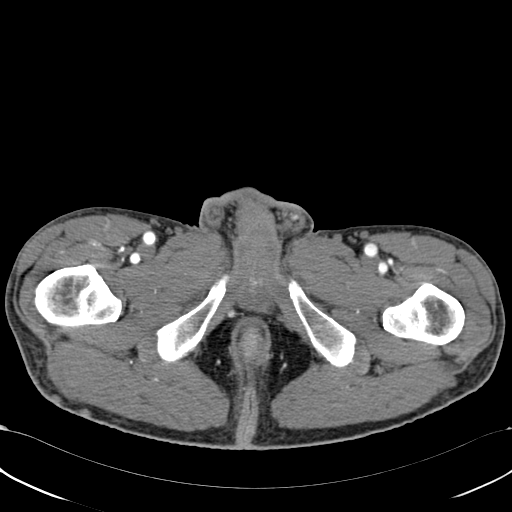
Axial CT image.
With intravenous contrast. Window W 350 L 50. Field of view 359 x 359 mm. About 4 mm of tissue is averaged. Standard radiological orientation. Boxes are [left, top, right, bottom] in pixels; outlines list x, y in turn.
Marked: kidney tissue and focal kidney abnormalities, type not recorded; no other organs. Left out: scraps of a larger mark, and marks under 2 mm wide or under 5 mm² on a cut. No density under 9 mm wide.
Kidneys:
This slice is roughly 22 cm below the level of the kidney and shows no kidney.